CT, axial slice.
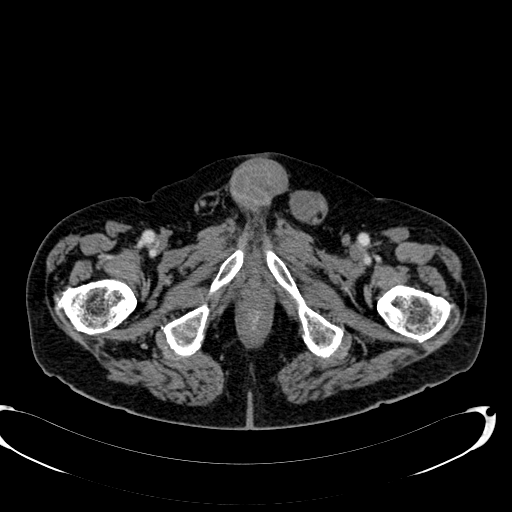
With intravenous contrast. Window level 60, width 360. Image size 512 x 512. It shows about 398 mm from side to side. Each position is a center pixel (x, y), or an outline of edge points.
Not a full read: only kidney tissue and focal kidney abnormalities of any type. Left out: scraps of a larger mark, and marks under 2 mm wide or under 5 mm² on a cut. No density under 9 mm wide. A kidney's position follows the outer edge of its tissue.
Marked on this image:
The slice lies below the level of the kidneys, by roughly 24 cm; no kidney tissue is cut.